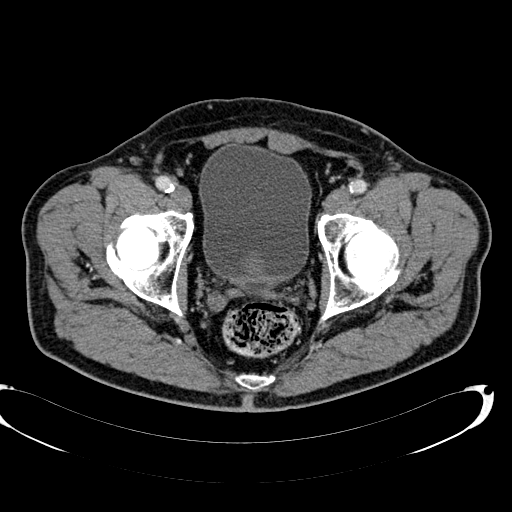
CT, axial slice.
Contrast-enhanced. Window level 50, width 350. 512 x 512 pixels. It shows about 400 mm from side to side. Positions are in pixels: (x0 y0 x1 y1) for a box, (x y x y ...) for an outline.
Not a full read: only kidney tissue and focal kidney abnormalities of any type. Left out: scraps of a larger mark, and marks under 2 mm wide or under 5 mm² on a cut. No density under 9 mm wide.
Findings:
The slice lies below the level of the kidney, by about 15 cm; no kidney tissue is cut.